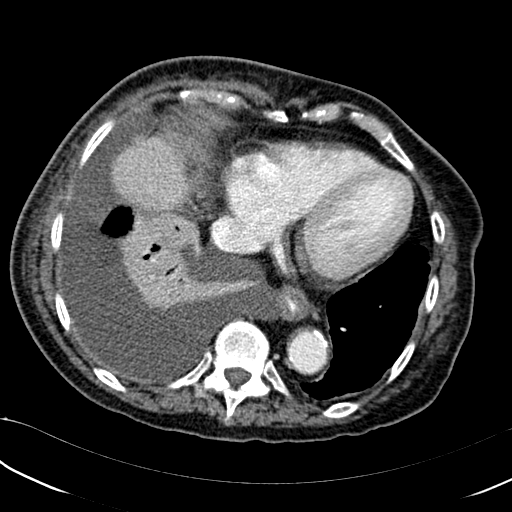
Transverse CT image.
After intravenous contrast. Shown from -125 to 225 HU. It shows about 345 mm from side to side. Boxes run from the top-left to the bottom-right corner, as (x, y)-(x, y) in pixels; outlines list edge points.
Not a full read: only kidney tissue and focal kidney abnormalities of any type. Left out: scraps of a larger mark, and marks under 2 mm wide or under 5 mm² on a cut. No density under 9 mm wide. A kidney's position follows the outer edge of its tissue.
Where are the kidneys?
The slice lies above the level of the kidney, by about 5 cm; no kidney tissue is cut.
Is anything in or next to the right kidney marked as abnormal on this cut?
No.
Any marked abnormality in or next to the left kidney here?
No.